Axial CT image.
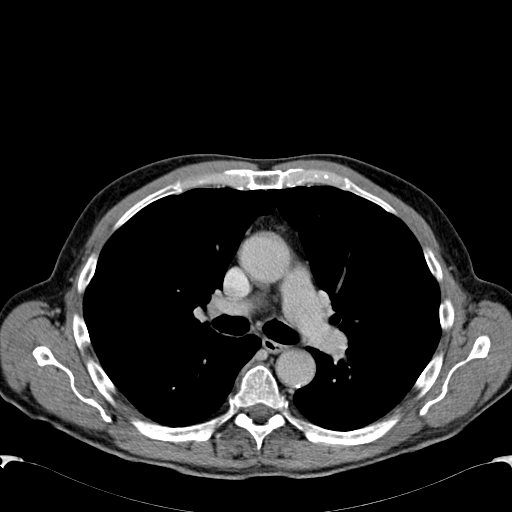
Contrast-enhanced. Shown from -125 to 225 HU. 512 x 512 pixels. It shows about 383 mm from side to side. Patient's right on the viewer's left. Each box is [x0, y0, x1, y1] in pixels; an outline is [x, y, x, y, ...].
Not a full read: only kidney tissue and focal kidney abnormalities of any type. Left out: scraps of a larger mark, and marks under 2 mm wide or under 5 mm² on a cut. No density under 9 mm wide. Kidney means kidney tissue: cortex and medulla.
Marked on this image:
The slice lies above the level of the kidneys, by roughly 15 cm; no kidney tissue is cut.